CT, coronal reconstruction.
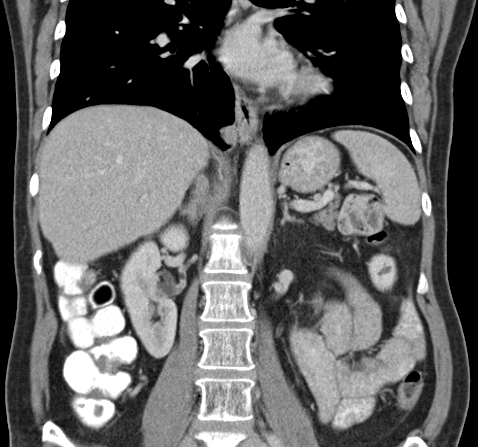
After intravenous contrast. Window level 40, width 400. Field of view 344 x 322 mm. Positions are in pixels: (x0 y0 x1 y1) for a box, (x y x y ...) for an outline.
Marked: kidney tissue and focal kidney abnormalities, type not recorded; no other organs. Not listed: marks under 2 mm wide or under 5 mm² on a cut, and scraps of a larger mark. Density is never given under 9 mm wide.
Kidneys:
Right kidney tissue: in two parts, outline (146 241 154 241 156 243 161 257 161 266 155 273 153 277 155 280 155 287 161 295 169 297 174 302 178 312 177 331 174 343 168 354 159 359 153 358 149 354 135 332 120 287 120 280 125 265 133 253) and outline (170 224 180 224 184 227 187 232 189 240 186 244 186 248 182 251 172 252 165 248 160 242 160 238 162 234). No left kidney on this image.